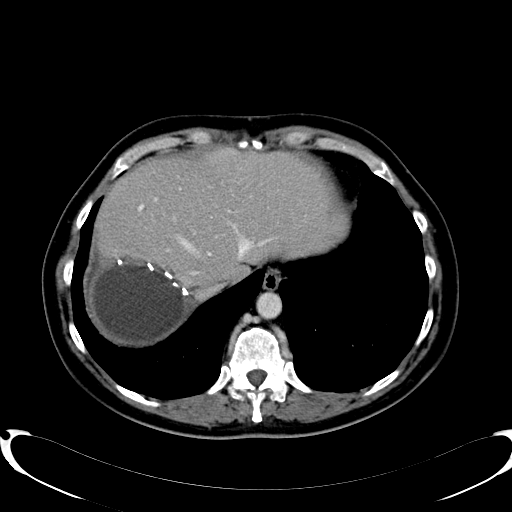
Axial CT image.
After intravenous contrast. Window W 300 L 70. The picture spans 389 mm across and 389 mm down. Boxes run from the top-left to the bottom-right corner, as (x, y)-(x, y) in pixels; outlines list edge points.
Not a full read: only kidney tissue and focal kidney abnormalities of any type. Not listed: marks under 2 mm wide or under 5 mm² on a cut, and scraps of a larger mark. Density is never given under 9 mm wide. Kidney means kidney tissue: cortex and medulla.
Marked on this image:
No kidney is on this slice, which lies roughly 3 cm above the level of the kidneys.